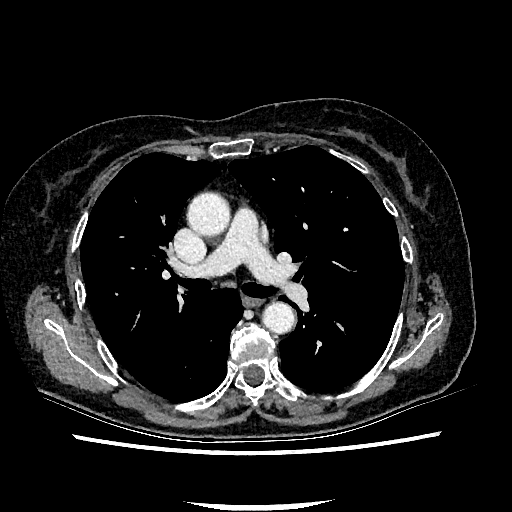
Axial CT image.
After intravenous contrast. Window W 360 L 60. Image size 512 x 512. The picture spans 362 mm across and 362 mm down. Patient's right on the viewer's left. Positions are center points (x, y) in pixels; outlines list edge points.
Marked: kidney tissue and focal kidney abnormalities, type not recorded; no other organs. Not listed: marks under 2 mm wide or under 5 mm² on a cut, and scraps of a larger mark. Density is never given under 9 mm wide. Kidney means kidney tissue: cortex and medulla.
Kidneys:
This slice is about 16 cm above the level of the kidneys and shows no kidney.